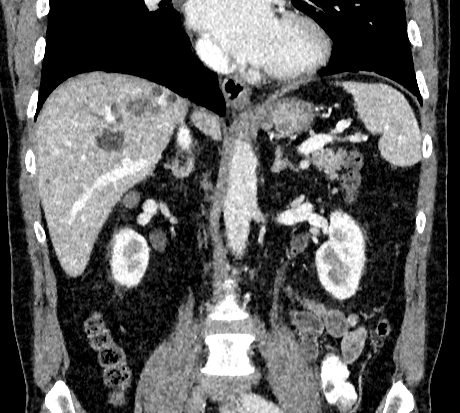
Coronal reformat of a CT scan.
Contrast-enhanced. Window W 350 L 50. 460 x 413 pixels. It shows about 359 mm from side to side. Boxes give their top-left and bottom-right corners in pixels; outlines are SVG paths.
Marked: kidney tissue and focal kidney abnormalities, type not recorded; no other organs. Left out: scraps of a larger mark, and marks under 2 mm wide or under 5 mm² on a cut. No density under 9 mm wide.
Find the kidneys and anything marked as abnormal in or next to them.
Right kidney tissue: outline M124 228L134 230L138 234L143 236L146 241V244L149 247V264L146 268L142 280L137 286L133 288L120 286L114 280L112 275V267L110 265V261L112 259L113 237L119 230Z. Left kidney tissue: outline M336 210L342 211L355 219L356 222L360 225L365 236L366 264L361 276L359 286L357 288L355 295L347 300L341 301L336 300L324 290V288L318 280L315 267L316 251L324 242L329 239V216Z.
The right kidney has a focal lesion of 16 mm, at x1=121 y1=191 x2=140 y2=210; separate from the kidney tissue on this cut, joined to it elsewhere; about 50 HU inside.
No focal lesion is recorded in the left kidney on this cut.